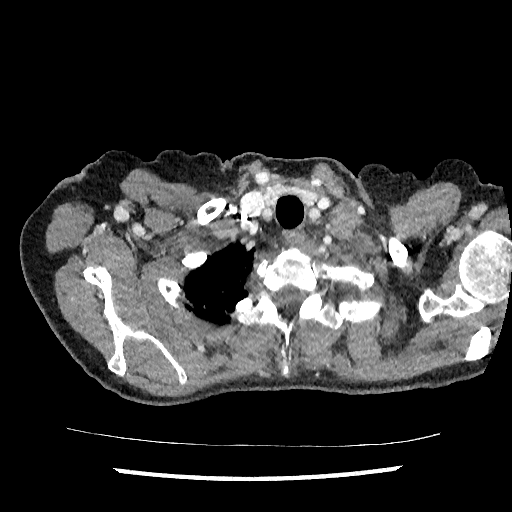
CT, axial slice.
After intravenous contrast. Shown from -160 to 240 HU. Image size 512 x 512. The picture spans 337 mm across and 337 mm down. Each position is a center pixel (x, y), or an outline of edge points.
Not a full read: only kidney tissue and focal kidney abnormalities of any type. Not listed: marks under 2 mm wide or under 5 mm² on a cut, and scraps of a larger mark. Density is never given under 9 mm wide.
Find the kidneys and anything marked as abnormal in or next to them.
No kidney is on this slice, which lies about 26 cm above the level of the kidneys.